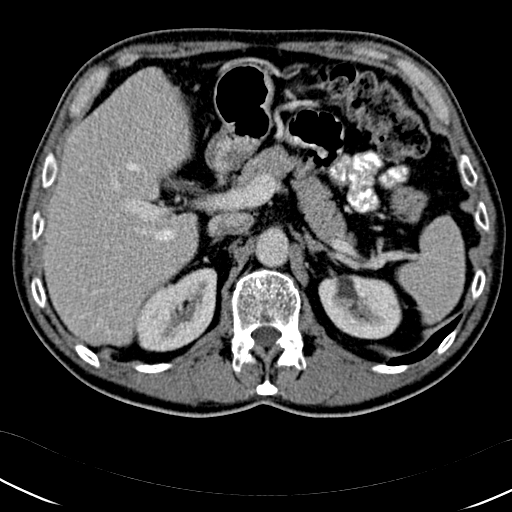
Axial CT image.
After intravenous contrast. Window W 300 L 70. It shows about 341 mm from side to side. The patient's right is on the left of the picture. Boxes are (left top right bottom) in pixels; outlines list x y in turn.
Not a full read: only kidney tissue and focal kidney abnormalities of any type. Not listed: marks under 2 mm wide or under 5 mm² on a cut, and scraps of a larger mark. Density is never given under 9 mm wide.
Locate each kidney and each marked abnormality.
Right kidney (136 267 219 353); the slice crosses its upper third. Left kidney tissue: outline (350 276 382 280 391 286 394 290 400 308 400 322 395 330 388 336 379 339 359 338 357 336 350 335 349 333 339 329 330 319 321 302 319 296 319 286 324 280 330 277 339 277 337 281 338 294 344 298 353 298 356 294 356 291 353 287 353 281); the slice crosses its upper third.
The left kidney has an abnormality of 16 mm, anteromedial part, at (336 275 357 299); about 5 HU inside, near water density, hypodense to the adjacent parenchyma (115 HU).
No focal abnormality is marked in the right kidney on this image.